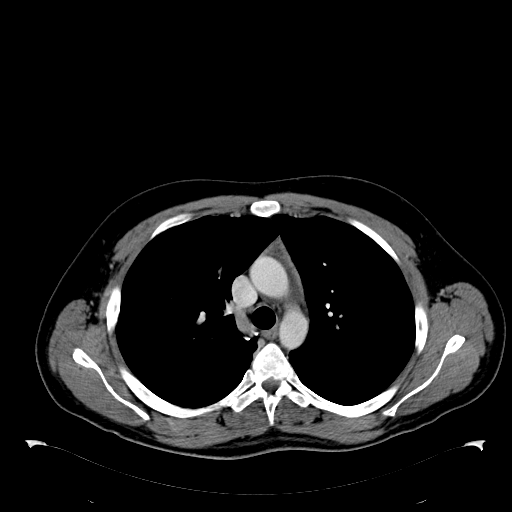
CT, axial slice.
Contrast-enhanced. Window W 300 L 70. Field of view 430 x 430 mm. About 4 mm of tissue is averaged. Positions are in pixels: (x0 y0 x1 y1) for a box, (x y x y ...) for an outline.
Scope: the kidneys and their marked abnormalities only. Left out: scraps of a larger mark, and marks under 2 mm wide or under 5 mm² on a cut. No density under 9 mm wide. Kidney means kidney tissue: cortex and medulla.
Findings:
The slice lies above the level of the kidneys, by roughly 19 cm; no kidney tissue is cut.